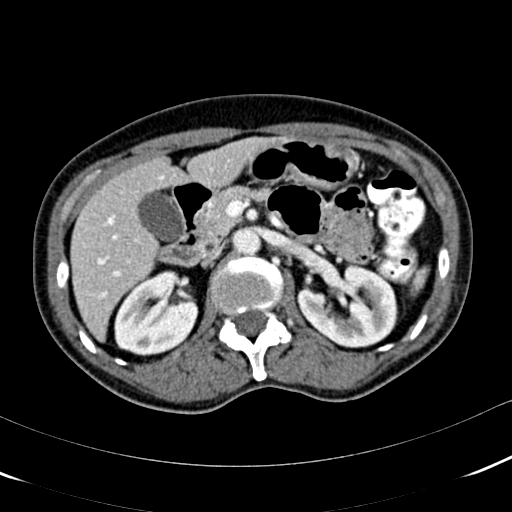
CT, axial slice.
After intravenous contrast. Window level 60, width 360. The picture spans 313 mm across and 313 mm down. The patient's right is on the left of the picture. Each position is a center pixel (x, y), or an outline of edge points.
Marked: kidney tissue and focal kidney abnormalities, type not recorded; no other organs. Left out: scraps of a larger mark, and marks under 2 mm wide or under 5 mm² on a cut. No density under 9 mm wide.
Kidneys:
Right kidney tissue: outline (161, 274) (173, 274) (176, 278) (176, 283) (173, 286) (173, 290) (170, 293) (151, 300) (149, 302) (149, 306) (152, 308) (162, 307) (163, 310) (165, 311) (167, 309) (191, 300) (195, 303) (197, 307) (197, 319) (195, 325) (190, 333) (186, 336) (186, 338) (176, 347) (158, 354) (137, 355) (119, 348) (116, 343) (114, 334) (115, 318) (117, 316) (117, 313) (119, 313) (119, 309) (124, 303) (124, 301) (129, 297) (132, 291) (136, 289) (137, 286); the slice crosses its mid portion. Left kidney tissue: outline (348, 267) (365, 268) (369, 272) (373, 272) (377, 275) (380, 275) (384, 280) (388, 281) (389, 285) (393, 288) (394, 295) (396, 296) (397, 319) (393, 330) (380, 342) (377, 342) (376, 344) (367, 345) (366, 347) (345, 347) (344, 345) (337, 344) (333, 340) (330, 340) (323, 332) (321, 332) (316, 327) (312, 326) (311, 323) (308, 321) (308, 318) (304, 316) (304, 313) (299, 308) (299, 291) (308, 289) (314, 291) (315, 293) (322, 294) (326, 298) (326, 308) (329, 311) (330, 315) (339, 317) (340, 319) (347, 319) (350, 316) (350, 304) (353, 301) (360, 301) (369, 308) (370, 308) (371, 302) (365, 291) (361, 288) (354, 288) (347, 285) (347, 282) (345, 281) (345, 272) (347, 271), cut through its mid portion.
No lesion is recorded in either kidney on this cut.